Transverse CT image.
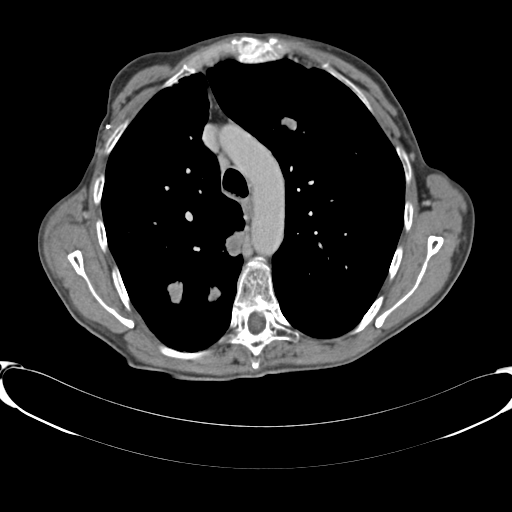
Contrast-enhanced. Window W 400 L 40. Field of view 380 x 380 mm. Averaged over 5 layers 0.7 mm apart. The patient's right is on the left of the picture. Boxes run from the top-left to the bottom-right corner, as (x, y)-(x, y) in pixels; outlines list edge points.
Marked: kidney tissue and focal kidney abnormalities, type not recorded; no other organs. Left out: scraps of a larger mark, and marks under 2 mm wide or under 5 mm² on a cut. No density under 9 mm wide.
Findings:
This slice is about 15 cm above the level of the kidneys and shows no kidney.